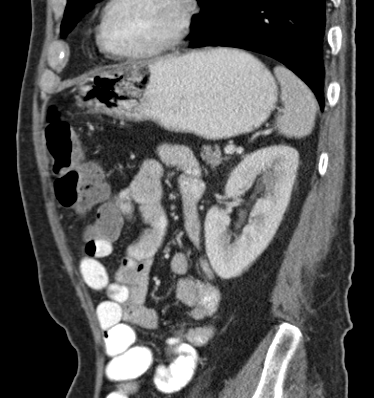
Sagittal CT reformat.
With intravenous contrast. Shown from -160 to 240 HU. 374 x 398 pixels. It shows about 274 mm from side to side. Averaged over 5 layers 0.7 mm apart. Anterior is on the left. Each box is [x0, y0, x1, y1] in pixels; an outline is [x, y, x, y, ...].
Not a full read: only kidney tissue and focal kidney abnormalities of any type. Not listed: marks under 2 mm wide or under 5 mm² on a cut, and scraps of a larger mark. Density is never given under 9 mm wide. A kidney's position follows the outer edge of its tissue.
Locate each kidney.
Left kidney tissue: outline [276, 145, 291, 146, 297, 151, 299, 155, 297, 177, 289, 202, 282, 217, 281, 223, 267, 248, 242, 274, 230, 279, 222, 278, 218, 276, 213, 269, 206, 253, 204, 222, 207, 212, 210, 208, 214, 206, 220, 207, 226, 212, 227, 228, 231, 235, 231, 239, 233, 241, 242, 232, 248, 223, 253, 205, 263, 197, 267, 188, 264, 182, 258, 178, 255, 180, 252, 185, 246, 189, 244, 193, 235, 196, 229, 196, 224, 193, 225, 184, 234, 169, 245, 157, 259, 149].
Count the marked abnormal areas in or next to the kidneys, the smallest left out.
None.
No focal abnormality is marked in the left kidney on this image.